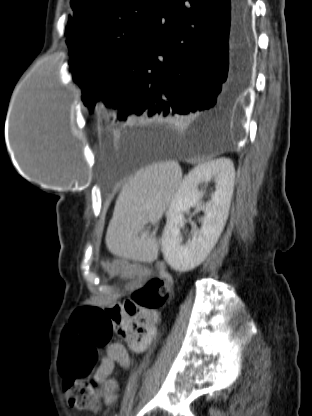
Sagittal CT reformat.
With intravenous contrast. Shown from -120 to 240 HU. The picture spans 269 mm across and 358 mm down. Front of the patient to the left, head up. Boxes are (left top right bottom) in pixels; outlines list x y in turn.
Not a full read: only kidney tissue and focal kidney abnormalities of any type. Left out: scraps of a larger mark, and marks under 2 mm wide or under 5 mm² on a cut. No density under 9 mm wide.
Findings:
The left renal parenchyma is at (159 155 237 275).
10 x 7 mm abnormality of the left kidney, at (196 180 208 193).